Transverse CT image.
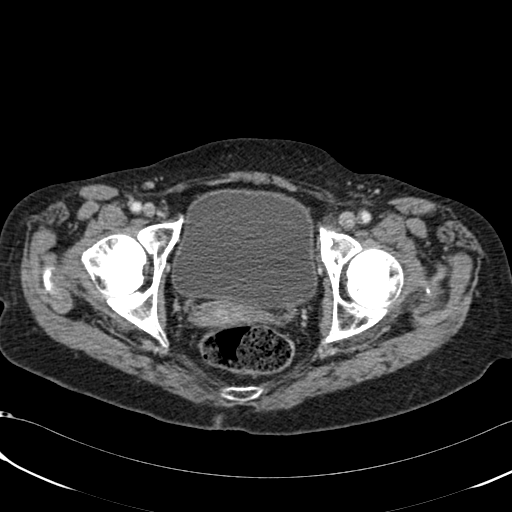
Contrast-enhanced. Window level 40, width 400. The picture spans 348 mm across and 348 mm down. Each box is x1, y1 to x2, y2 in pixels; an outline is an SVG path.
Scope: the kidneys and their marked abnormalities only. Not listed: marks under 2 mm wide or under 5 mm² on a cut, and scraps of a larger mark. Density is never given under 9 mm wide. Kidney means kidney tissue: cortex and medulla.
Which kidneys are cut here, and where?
No kidney is on this slice, which lies about 15 cm below the level of the kidneys.
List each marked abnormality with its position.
None.